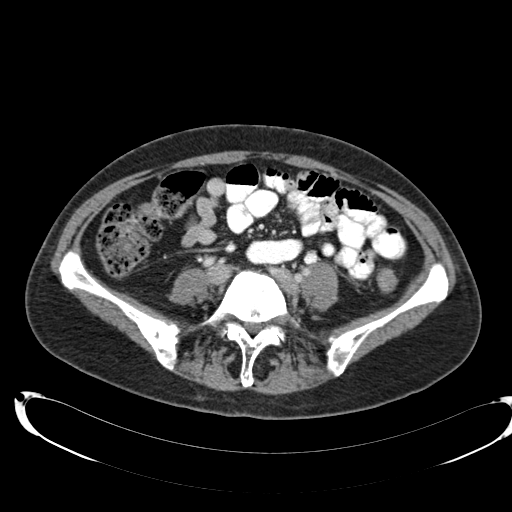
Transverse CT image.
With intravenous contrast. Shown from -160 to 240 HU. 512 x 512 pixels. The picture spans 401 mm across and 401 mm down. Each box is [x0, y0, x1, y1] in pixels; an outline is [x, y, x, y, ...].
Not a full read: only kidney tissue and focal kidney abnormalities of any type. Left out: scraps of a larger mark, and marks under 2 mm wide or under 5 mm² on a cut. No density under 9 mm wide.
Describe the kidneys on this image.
The slice lies below the level of the kidneys, by less than 3 cm; no kidney tissue is cut.